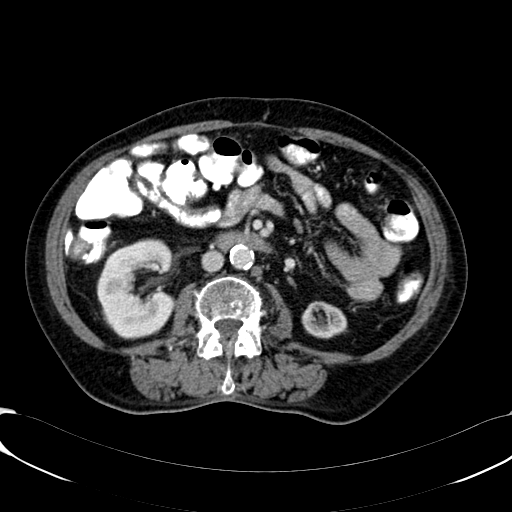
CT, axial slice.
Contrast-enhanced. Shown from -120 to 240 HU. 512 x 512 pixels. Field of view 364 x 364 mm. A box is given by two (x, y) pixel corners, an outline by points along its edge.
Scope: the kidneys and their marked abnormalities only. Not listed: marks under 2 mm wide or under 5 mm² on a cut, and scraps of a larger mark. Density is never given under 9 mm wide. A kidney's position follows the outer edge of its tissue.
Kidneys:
The right renal parenchyma is at (96, 238)-(176, 340), cut through its interpolar region. Left kidney (300, 300)-(349, 341), cut through its lower pole.
No abnormality is recorded in either kidney on this cut.